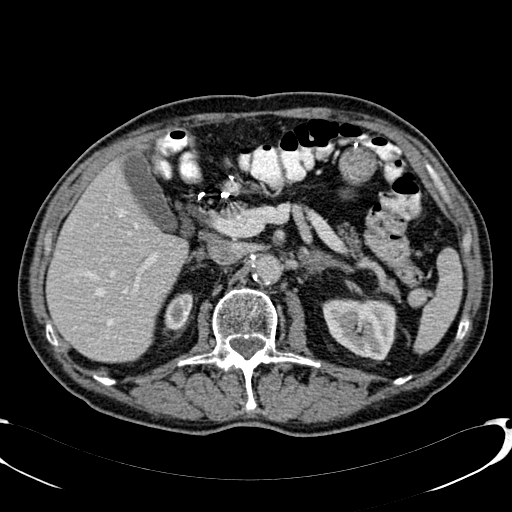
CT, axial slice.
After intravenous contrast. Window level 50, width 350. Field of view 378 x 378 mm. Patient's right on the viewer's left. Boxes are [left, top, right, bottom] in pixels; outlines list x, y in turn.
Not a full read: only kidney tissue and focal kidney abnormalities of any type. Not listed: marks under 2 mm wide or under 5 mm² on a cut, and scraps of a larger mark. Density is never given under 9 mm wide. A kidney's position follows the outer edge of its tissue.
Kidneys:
Right kidney tissue: [163, 291, 194, 332], at the level of its upper pole. The left renal parenchyma is at [320, 297, 399, 362], at the level of its upper pole.
No focal abnormality is marked in either kidney on this image.